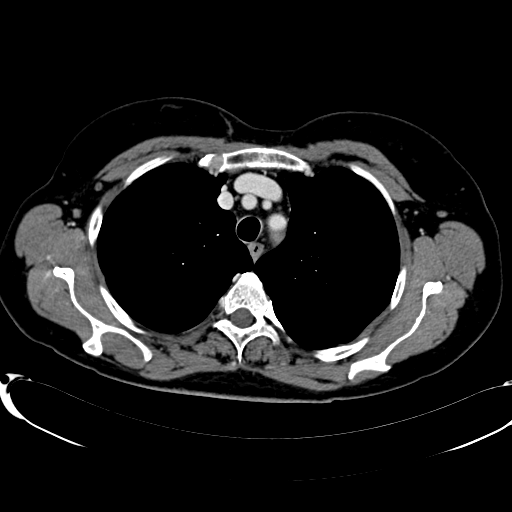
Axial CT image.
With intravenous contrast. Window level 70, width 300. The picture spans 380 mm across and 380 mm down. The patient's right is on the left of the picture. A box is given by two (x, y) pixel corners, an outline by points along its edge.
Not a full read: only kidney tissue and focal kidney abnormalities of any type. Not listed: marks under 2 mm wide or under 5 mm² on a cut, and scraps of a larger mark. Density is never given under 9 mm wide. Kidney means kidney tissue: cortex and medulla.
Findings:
This slice is roughly 24 cm above the level of the kidneys and shows no kidney.